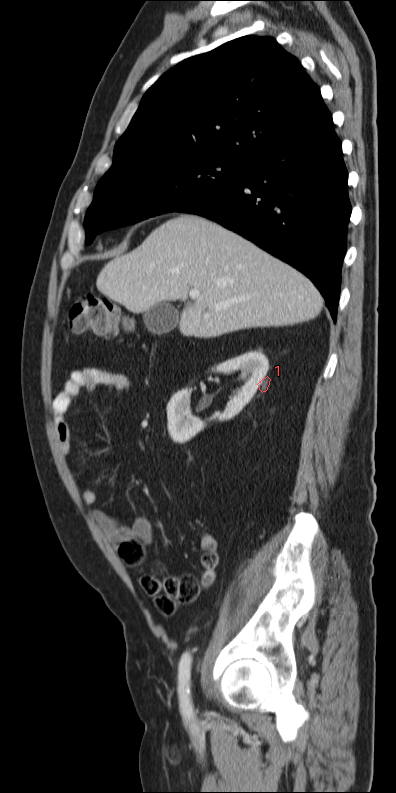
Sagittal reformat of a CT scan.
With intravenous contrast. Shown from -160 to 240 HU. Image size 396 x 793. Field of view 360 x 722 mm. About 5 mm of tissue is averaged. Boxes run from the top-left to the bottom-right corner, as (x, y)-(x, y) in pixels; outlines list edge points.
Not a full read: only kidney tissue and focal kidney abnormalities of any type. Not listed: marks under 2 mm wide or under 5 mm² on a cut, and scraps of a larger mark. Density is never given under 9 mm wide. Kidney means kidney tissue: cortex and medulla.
Right kidney tissue: in two parts, outline (184, 387) (189, 388) (190, 390) (190, 406) (192, 412) (198, 418) (205, 421) (205, 426) (188, 443) (175, 443) (170, 438) (168, 431) (167, 405) (173, 395) and outline (248, 351) (262, 351) (266, 355) (269, 361) (269, 371) (267, 373) (267, 376) (265, 380) (262, 382) (262, 384) (259, 385) (258, 391) (251, 401) (235, 417) (227, 421) (219, 421) (218, 414) (220, 414) (226, 409) (228, 401) (246, 384) (246, 378) (248, 377) (242, 375) (246, 372) (241, 369) (236, 369) (234, 371) (230, 371) (227, 374) (223, 374) (217, 371) (215, 366) (221, 364) (228, 359) (233, 359) (237, 356) (240, 356).
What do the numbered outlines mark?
1. The right kidney has a lesion of 1.2 x 0.7 cm, posterior part.